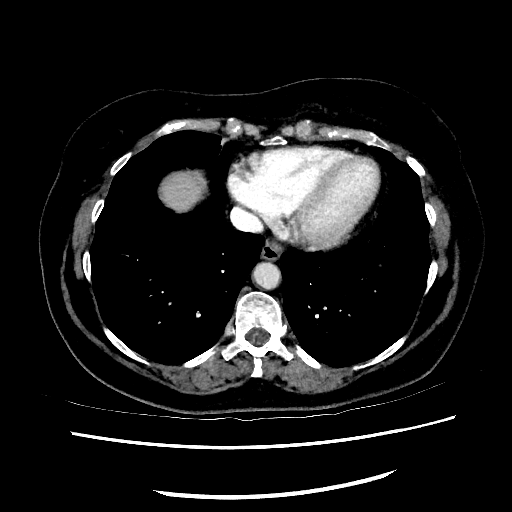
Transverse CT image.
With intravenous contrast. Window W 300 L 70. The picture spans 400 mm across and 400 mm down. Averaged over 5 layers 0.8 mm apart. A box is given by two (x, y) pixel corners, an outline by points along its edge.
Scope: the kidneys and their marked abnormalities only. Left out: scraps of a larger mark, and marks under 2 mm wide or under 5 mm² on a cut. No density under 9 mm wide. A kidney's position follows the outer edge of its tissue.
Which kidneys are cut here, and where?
No kidney is on this slice, which lies about 5 cm above the level of the kidneys.
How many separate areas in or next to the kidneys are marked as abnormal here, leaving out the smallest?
None.